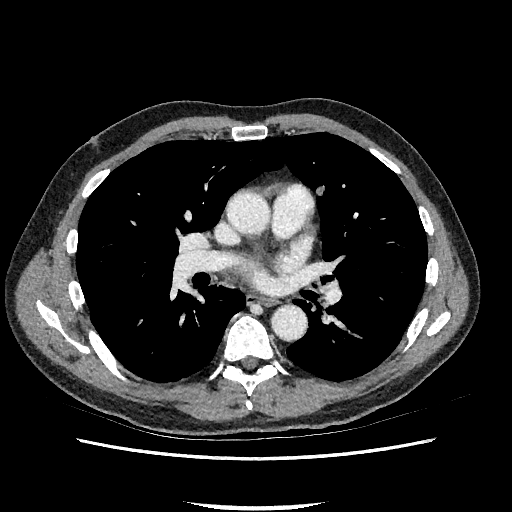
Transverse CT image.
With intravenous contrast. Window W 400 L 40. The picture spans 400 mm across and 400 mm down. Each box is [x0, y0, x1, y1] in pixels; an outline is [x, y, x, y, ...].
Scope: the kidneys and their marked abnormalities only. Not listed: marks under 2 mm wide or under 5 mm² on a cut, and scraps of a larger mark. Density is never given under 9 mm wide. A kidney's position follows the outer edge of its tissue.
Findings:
No kidney is on this slice, which lies about 13 cm above the level of the kidneys.